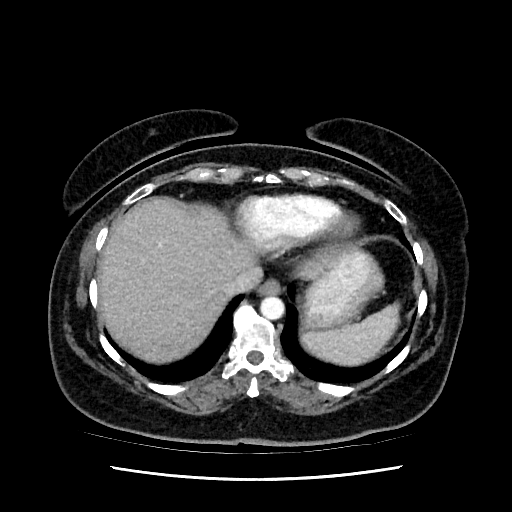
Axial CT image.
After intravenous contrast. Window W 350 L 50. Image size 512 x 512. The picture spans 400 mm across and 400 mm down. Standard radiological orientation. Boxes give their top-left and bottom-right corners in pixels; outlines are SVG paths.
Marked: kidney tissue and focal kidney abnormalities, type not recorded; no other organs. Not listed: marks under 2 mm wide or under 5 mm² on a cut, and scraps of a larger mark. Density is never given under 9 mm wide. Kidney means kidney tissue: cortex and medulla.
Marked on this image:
The slice lies above the level of the kidneys, by about 5 cm; no kidney tissue is cut.